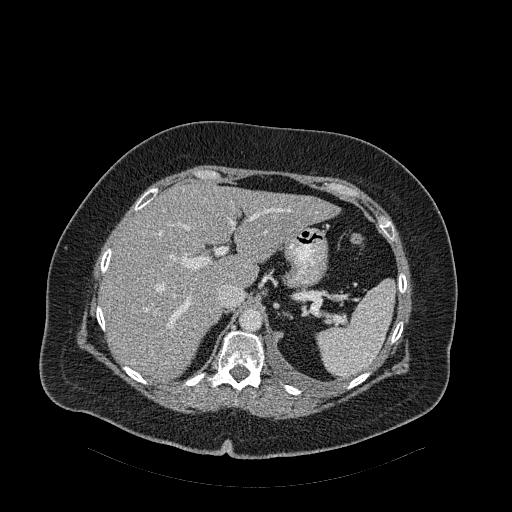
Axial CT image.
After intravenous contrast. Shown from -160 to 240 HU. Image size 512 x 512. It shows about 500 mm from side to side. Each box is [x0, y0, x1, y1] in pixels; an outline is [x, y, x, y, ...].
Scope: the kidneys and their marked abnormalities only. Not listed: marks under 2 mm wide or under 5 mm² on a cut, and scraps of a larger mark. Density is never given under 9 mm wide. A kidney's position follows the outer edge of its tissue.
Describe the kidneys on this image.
The slice lies above the level of the kidneys, by less than 3 cm; no kidney tissue is cut.